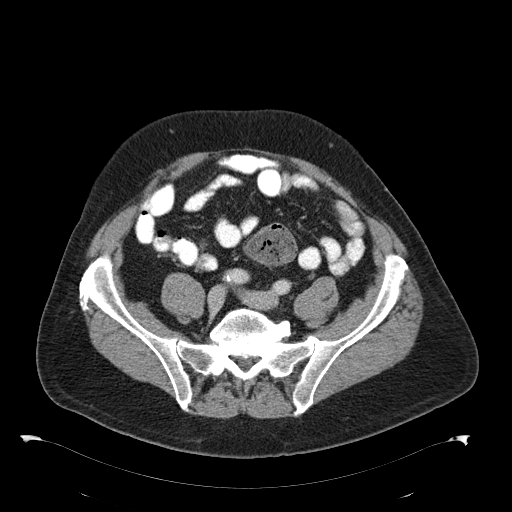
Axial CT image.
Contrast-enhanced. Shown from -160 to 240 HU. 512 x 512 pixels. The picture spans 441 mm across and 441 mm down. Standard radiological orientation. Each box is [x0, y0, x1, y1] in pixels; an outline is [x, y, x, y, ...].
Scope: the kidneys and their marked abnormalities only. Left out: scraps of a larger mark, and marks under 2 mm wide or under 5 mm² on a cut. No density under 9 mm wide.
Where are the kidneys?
The slice lies below the level of the kidneys, by about 8 cm; no kidney tissue is cut.
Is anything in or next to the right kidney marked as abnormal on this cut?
No.
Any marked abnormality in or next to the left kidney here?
No.